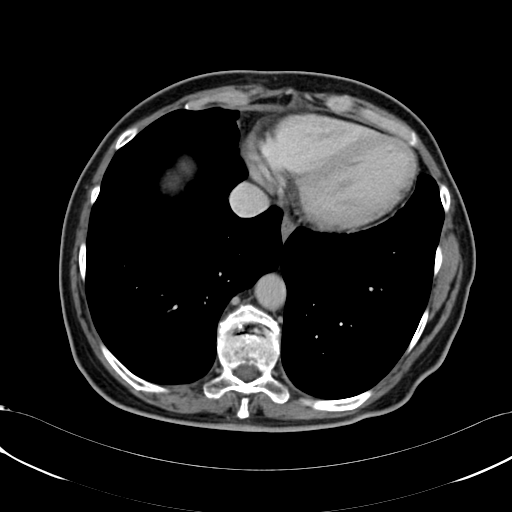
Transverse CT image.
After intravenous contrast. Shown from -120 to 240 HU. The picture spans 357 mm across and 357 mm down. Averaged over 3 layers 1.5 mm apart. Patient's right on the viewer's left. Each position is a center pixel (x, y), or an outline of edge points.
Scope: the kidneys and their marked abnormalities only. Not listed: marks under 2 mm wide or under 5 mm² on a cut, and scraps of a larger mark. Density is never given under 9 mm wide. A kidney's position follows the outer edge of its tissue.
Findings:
This slice is about 8 cm above the level of the kidneys and shows no kidney.